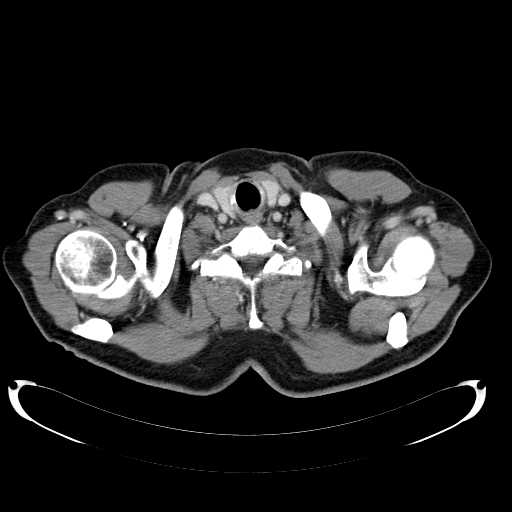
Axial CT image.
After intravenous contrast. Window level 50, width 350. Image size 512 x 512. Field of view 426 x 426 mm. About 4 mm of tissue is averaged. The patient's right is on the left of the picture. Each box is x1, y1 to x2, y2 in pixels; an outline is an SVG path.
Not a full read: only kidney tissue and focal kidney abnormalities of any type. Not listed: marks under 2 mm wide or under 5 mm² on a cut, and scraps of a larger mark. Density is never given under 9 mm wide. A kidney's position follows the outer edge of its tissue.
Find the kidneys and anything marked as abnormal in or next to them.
The slice lies above the level of the kidneys, by about 28 cm; no kidney tissue is cut.